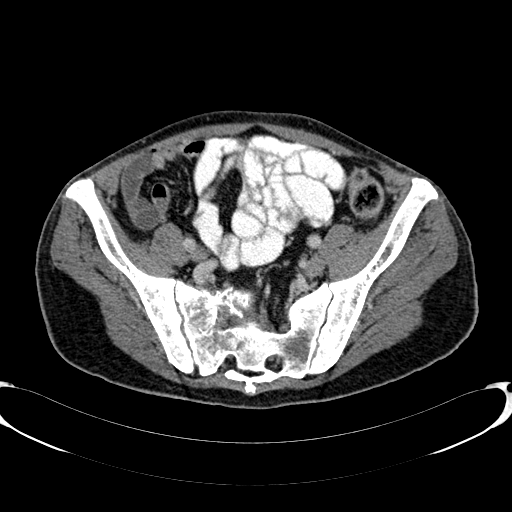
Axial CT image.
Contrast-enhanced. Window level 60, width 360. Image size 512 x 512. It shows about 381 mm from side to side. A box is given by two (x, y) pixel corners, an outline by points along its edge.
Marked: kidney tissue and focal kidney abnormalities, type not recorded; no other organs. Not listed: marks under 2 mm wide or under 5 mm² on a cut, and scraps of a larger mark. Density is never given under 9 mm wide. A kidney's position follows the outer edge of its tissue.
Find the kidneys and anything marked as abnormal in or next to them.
This slice is about 11 cm below the level of the kidneys and shows no kidney.